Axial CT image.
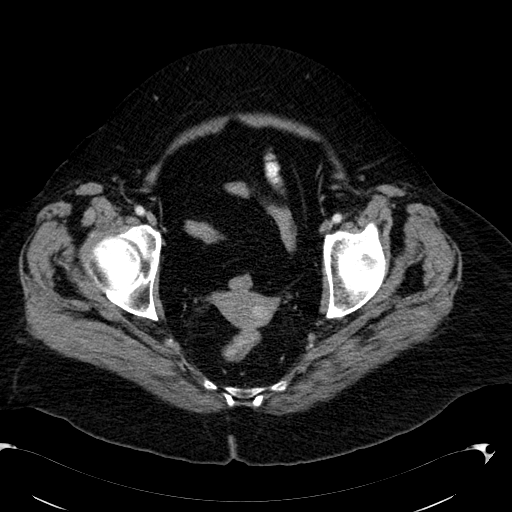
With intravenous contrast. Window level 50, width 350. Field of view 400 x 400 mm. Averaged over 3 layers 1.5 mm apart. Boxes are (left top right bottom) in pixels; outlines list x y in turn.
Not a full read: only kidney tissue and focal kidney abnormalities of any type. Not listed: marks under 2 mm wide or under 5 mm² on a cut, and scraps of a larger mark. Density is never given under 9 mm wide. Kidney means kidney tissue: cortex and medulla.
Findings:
No kidney is on this slice, which lies roughly 15 cm below the level of the kidneys.